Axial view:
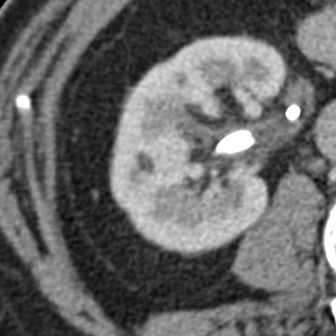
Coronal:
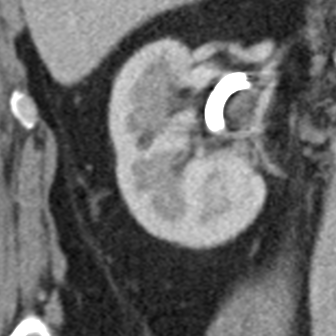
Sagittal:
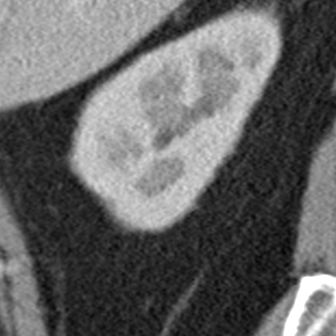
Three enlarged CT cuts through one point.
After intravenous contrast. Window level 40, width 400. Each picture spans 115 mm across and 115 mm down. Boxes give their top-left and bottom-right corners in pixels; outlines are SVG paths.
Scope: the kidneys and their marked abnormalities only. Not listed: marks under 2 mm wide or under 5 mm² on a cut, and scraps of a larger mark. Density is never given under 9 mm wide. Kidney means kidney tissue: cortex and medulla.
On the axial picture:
Right kidney tissue: outline M212 38H248L266 43L277 51V54L283 62L284 78L278 91L271 98H259L250 90L238 89L235 86L227 85L223 86L216 93V100L213 101L211 105L192 108L187 112L189 122L184 126L183 130L186 141V161L190 168V176L187 178V182L191 185H194L195 175H201L202 188L206 190L214 180H223L226 175L233 173L236 168H251L253 169V173L266 185V204L258 218L233 239L208 250L182 252L164 248L161 245L146 239L140 230L133 224L131 217L127 215L112 191V157L116 149L118 125L123 117L125 102L134 86L139 83L154 66L165 63L167 59L174 57L178 52L191 46L194 42Z; the slice crosses its middle third.
- The right kidney has a lesion of 8 x 6 mm, lateral part, at x1=135 y1=149 x2=157 y2=175.
- Right renal lesion, at x1=175 y1=72 x2=189 y2=87; only its edge is cut here.
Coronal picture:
Right kidney tissue: outline M168 38L180 39L190 50V68L187 78L184 84L174 91L169 105L170 113L174 116L182 117L185 120L186 138L188 142L185 154L189 157H193L199 153H205L214 160H224L233 156L246 158L251 162L253 169L260 175L266 189L257 215L245 229L233 239L207 248L182 246L147 231L127 204L123 190L118 182L116 171L117 158L108 126V112L113 86L119 72L128 59L145 44L157 39Z.
8 x 6 mm lesion of the right kidney, middle third, at x1=134 y1=129 x2=157 y2=153.
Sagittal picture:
Right kidney tissue: outline M252 8L269 11L276 18L279 28V54L267 83L263 87L259 98L251 108L250 113L244 122L239 140L221 163L210 181L202 189L191 209L183 217L157 231H135L127 228L123 223L115 219L107 204L78 177L73 166L72 150L75 143L77 123L86 102L100 86L130 65L136 58L146 54L161 44L170 42L177 37L187 34L211 19L234 11Z.
The right kidney has a lesion of 8 x 6 mm, middle third, at x1=149 y1=130 x2=175 y2=153.
Right renal lesion, at x1=186 y1=110 x2=202 y2=123; under 5 mm on this cut.
The right kidney has a lesion of 7 x 4 mm, posterior part, at x1=193 y1=96 x2=215 y2=118.
Axial x1=135 y1=149 x2=157 y2=175, coronal x1=134 y1=129 x2=157 y2=153 and sagittal x1=149 y1=130 x2=175 y2=153 show the same lesion: right kidney, lateral middle third, transverse 6 mm, AP 8 mm, craniocaudal 7 mm.